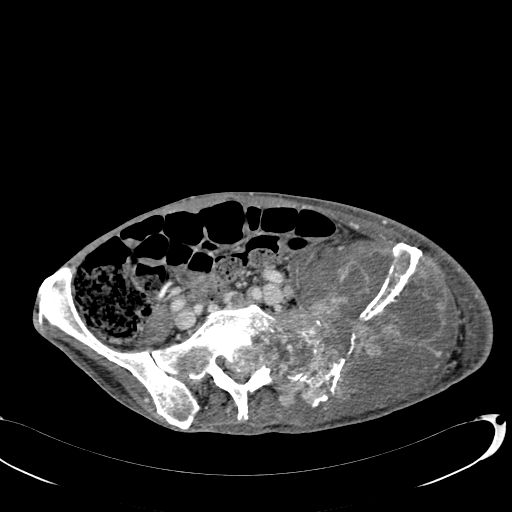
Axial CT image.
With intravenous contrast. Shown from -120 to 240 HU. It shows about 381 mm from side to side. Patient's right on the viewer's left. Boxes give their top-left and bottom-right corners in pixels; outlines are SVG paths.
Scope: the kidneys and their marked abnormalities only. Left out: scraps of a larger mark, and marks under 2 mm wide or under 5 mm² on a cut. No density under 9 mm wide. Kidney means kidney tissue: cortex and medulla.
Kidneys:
No kidney is on this slice, which lies roughly 3 cm below the level of the kidney.